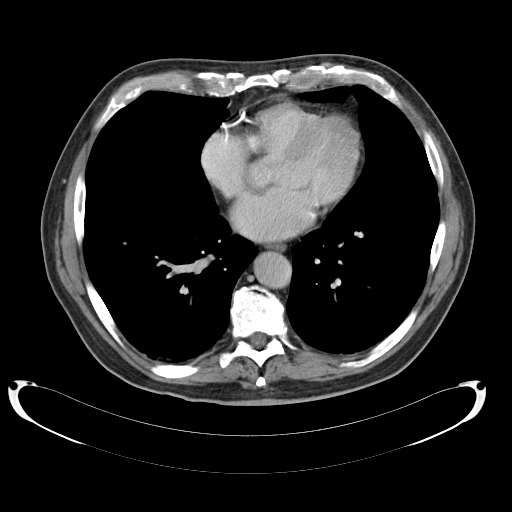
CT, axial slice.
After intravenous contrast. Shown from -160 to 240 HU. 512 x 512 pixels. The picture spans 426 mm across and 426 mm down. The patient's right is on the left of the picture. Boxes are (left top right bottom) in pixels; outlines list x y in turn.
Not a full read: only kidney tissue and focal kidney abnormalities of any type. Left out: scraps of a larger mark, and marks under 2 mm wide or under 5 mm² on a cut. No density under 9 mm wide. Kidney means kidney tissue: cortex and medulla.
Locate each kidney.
The slice lies above the level of the kidneys, by roughly 8 cm; no kidney tissue is cut.
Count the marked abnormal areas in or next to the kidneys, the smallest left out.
None.